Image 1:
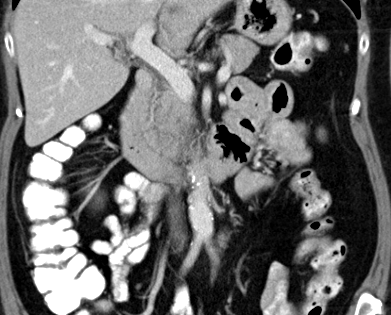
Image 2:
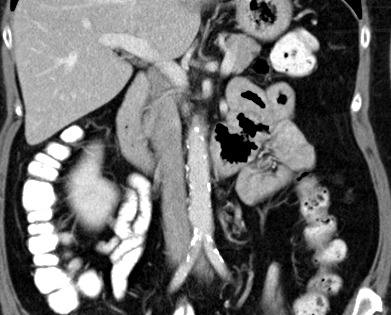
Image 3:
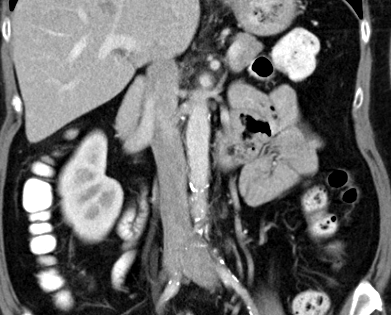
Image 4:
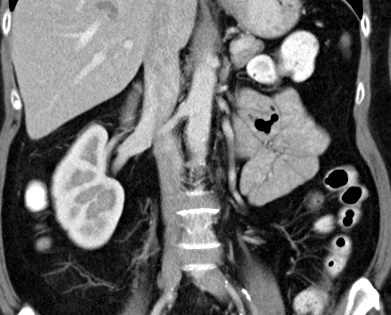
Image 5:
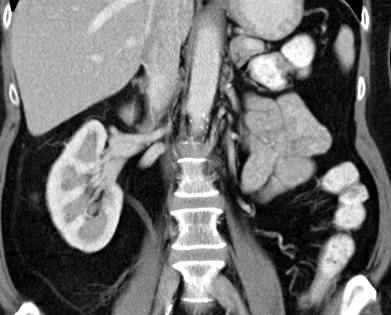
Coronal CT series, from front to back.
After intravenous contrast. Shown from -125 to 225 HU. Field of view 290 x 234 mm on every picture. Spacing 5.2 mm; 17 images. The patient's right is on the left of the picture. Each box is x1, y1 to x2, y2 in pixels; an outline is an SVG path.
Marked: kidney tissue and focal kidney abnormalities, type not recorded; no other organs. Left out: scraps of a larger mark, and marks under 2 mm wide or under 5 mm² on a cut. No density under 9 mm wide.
Right kidney: first seen on image 2. Image 3: right kidney x1=55 y1=129 x2=126 y2=245. No focal abnormality is marked on images 1 to 5.
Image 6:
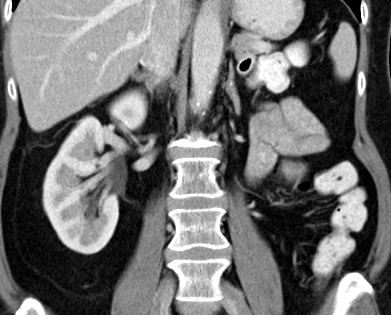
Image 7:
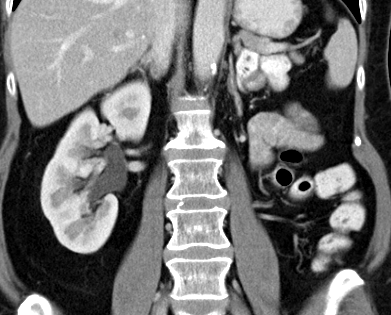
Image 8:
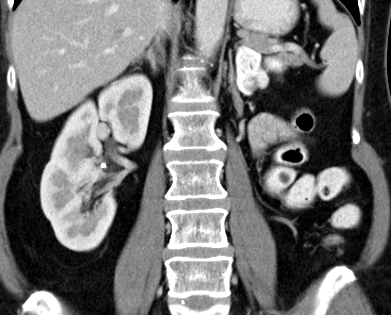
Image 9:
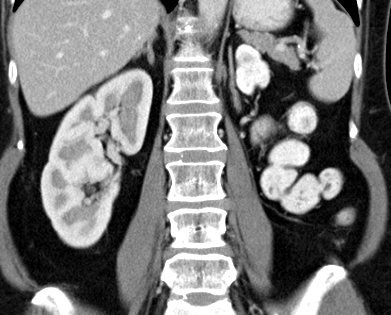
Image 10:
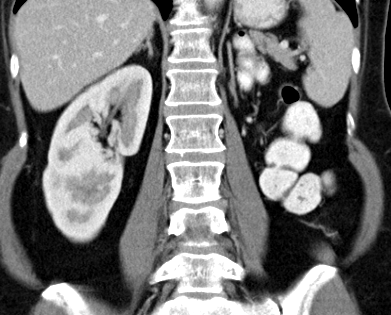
No focal abnormality is marked on images 6 to 10.
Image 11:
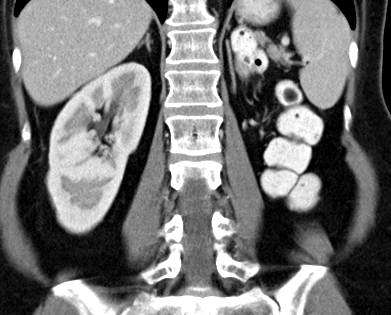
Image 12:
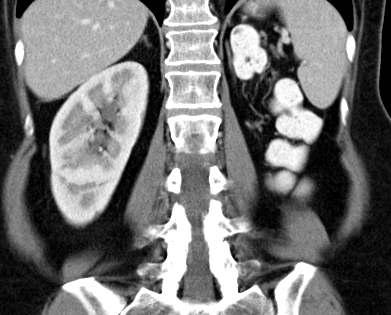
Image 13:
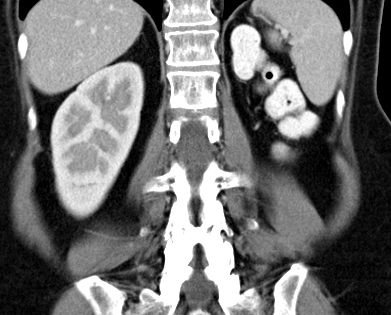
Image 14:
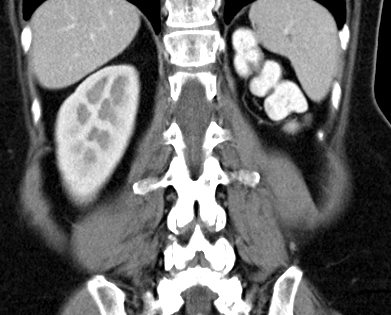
Image 14: right kidney x1=53 y1=63 x2=142 y2=209. Images 11 to 14: no focal abnormality recorded.
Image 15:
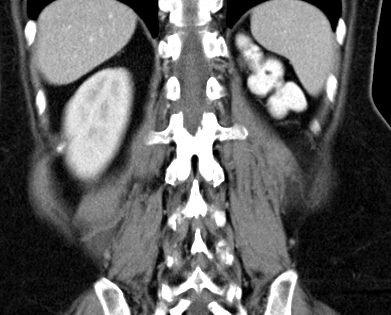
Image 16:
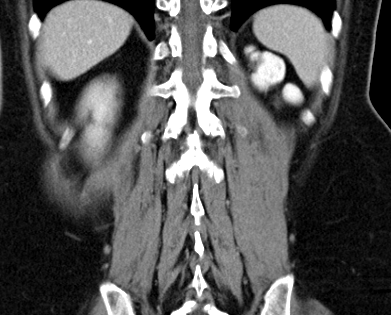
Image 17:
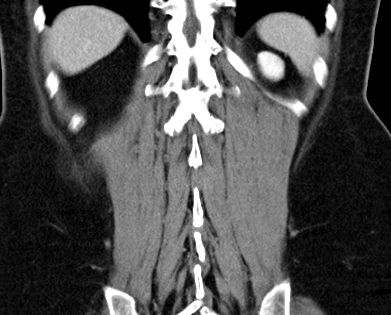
On image 15, right kidney x1=61 y1=66 x2=135 y2=182. No focal abnormality is marked on images 15 to 17. The right kidney ends on image 16.
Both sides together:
The right kidney measures about 15 cm from pole to pole (tissue volume about 330 mL), with no marked focal abnormalities.
The left renal fossa holds no kidney.